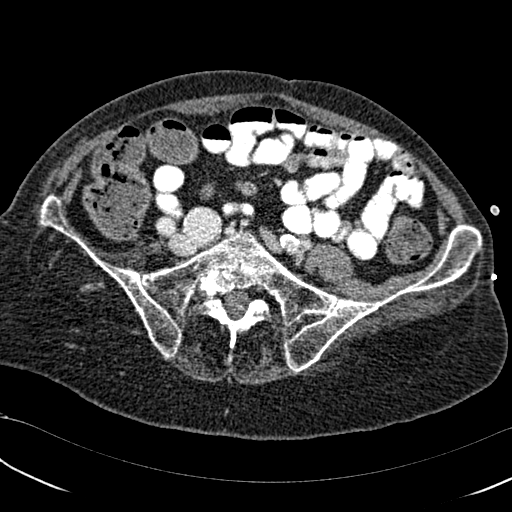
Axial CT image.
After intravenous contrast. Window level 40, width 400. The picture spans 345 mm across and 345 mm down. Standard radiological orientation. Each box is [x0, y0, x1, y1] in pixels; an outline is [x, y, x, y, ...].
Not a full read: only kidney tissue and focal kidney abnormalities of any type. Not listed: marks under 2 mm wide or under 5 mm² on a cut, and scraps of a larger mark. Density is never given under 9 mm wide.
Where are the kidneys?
This slice is about 7 cm below the level of the kidney and shows no kidney.
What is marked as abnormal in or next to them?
None.